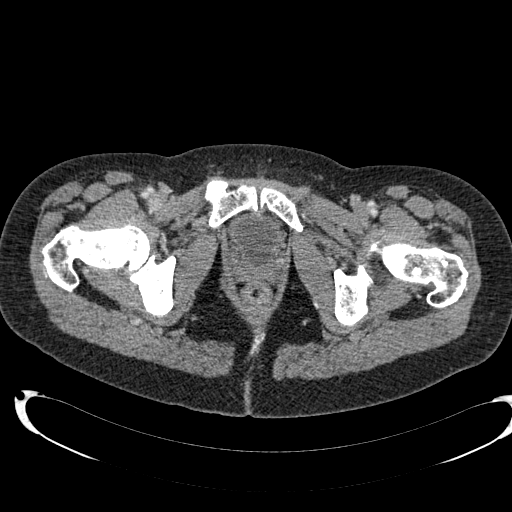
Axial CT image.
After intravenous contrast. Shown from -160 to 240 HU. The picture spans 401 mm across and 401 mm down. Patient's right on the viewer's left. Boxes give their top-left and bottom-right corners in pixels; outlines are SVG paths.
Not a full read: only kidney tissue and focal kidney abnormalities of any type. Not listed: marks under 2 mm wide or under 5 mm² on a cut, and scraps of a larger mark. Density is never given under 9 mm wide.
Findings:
The slice lies below the level of the kidneys, by roughly 16 cm; no kidney tissue is cut.